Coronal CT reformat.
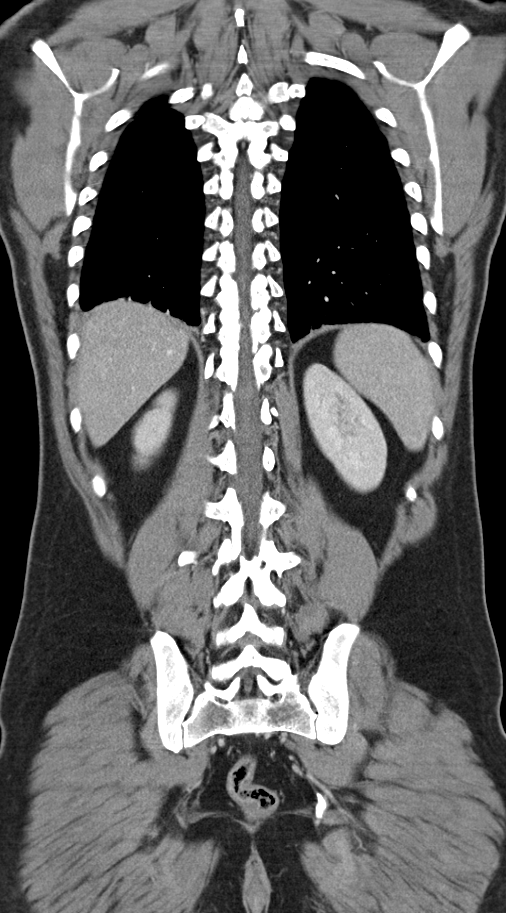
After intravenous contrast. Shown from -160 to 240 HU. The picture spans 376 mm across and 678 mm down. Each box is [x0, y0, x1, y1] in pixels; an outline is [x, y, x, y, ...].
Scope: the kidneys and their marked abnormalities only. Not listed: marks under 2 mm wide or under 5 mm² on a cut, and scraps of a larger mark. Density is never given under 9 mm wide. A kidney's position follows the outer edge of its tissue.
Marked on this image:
Right kidney [132, 390, 178, 468]. Left kidney tissue: [302, 362, 389, 492].
No focal lesion is recorded in either kidney on this cut.